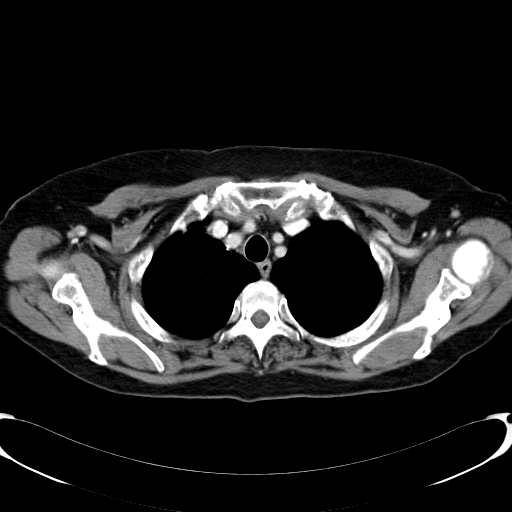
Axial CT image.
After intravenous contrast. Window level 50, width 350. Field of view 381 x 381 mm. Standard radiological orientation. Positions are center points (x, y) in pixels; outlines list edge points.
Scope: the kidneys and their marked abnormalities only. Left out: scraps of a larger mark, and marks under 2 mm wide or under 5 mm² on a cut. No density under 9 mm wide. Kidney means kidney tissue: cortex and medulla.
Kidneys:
The slice lies above the level of the kidney, by roughly 23 cm; no kidney tissue is cut.